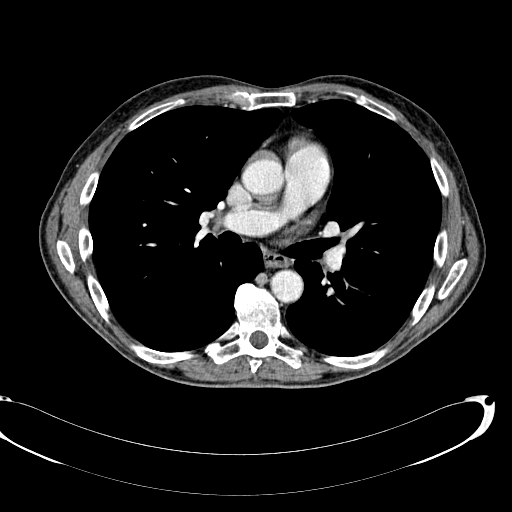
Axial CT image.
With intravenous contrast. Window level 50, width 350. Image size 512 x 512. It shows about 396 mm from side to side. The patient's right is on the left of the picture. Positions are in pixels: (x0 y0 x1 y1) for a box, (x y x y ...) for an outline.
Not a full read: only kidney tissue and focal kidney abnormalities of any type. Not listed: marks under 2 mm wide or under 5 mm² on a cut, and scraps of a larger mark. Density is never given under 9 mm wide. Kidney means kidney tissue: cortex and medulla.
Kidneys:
The slice lies above the level of the kidney, by roughly 13 cm; no kidney tissue is cut.